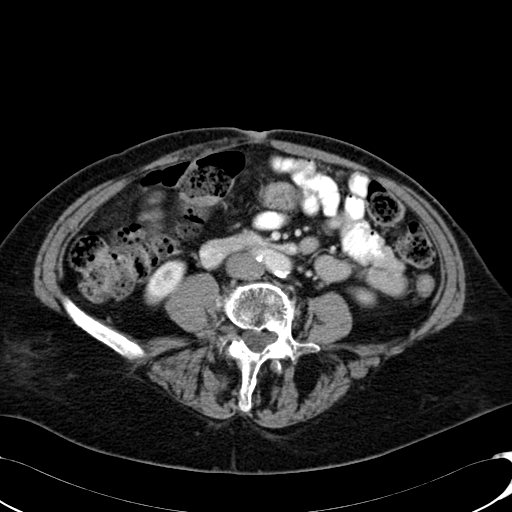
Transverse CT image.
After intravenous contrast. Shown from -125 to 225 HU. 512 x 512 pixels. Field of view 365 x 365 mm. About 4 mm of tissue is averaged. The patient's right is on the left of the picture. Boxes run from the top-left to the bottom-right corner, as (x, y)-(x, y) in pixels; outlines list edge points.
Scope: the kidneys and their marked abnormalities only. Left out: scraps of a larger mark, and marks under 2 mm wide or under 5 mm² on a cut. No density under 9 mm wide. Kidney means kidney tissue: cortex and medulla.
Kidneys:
Right kidney (144, 259)-(187, 306); the slice crosses its lower third. The left renal parenchyma is at (355, 287)-(377, 304).
No focal lesion is recorded in either kidney on this cut.